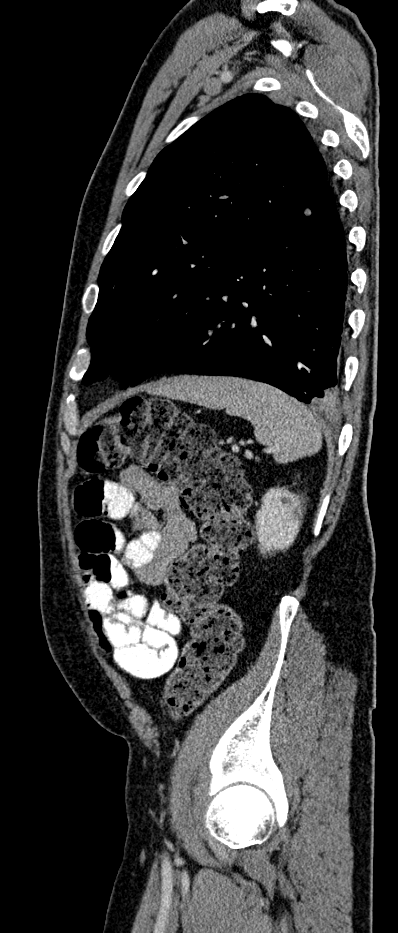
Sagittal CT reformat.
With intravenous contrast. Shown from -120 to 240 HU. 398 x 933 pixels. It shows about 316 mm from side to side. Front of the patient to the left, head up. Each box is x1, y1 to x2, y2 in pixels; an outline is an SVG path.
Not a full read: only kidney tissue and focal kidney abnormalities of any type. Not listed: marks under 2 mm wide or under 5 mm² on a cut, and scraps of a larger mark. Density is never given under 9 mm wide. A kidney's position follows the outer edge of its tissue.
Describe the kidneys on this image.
Left kidney tissue: outline M275 487H283L293 495H296L304 500L302 505L304 513L301 520L299 531L292 542L291 548L279 552L272 557H264L257 549L261 543V541L259 539V534L254 525L256 523L258 508L261 501Z.
The left kidney shows no marked abnormality here.